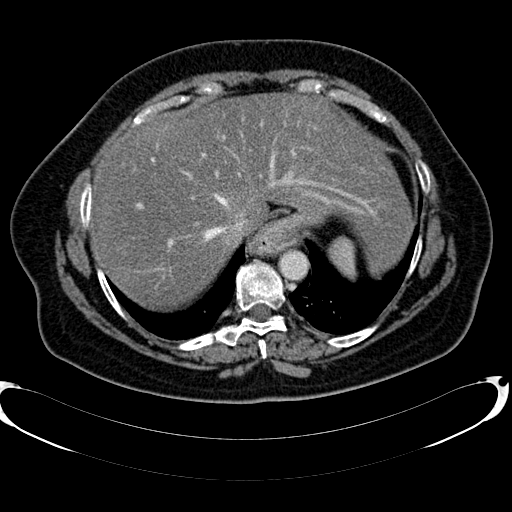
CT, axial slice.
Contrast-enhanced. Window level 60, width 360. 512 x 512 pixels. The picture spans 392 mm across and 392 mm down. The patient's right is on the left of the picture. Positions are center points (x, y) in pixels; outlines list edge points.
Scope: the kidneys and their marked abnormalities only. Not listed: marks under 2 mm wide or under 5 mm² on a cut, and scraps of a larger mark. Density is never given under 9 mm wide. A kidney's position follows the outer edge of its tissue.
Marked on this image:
No kidney is on this slice, which lies roughly 5 cm above the level of the kidneys.